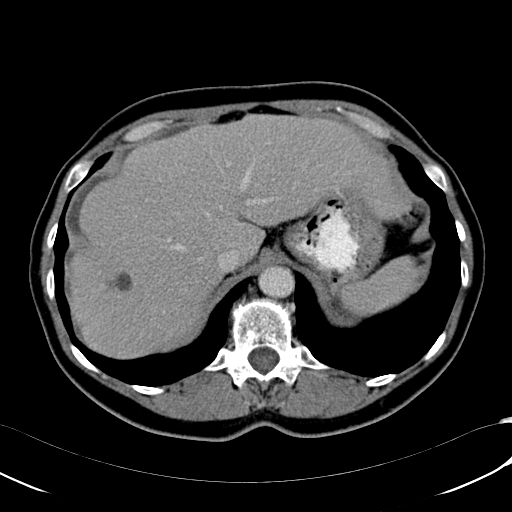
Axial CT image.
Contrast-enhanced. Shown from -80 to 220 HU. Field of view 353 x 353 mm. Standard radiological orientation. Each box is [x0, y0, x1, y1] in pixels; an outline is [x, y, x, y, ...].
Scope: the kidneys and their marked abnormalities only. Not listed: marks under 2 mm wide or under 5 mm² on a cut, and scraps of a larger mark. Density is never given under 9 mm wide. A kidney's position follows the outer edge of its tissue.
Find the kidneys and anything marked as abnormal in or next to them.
No kidney is on this slice, which lies less than 3 cm above the level of the kidneys.